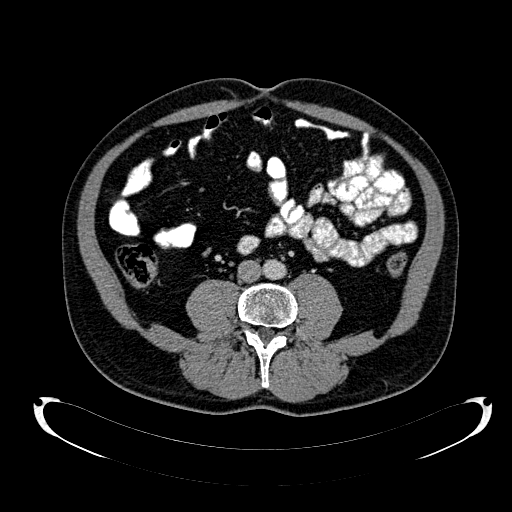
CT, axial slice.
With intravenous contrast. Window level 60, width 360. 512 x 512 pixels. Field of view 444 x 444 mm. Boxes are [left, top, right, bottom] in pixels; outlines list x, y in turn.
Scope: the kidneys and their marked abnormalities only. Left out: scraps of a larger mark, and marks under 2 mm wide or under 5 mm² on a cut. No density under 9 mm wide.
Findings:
The slice lies below the level of the kidneys, by less than 3 cm; no kidney tissue is cut.